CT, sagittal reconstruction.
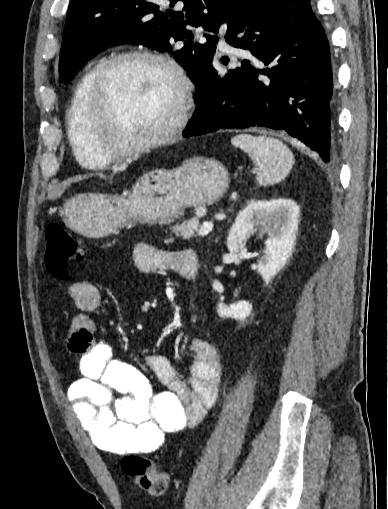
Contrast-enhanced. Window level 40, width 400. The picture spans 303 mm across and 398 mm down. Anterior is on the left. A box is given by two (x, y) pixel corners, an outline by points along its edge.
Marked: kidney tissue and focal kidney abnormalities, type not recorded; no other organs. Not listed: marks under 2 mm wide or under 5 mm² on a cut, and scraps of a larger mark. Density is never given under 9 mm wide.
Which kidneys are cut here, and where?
Left kidney tissue: in two parts, outline (238, 300) (247, 300) (252, 304) (252, 313) (248, 319) (239, 321) (238, 320) (220, 318) (217, 313) (217, 304) (220, 301) (225, 304) (229, 304) (233, 302) (236, 302) and outline (274, 198) (289, 198) (297, 203) (299, 207) (298, 232) (295, 238) (292, 256) (285, 266) (276, 275) (271, 284) (268, 287) (264, 287) (261, 276) (254, 269) (254, 266) (256, 265) (261, 254) (265, 249) (267, 235) (263, 231) (255, 232) (247, 244) (246, 253) (230, 252) (227, 248) (227, 239) (230, 228) (233, 225) (235, 219) (240, 211) (248, 204) (249, 201) (272, 200).
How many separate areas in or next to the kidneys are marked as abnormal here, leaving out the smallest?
None.
The left kidney shows no marked focal abnormality here.